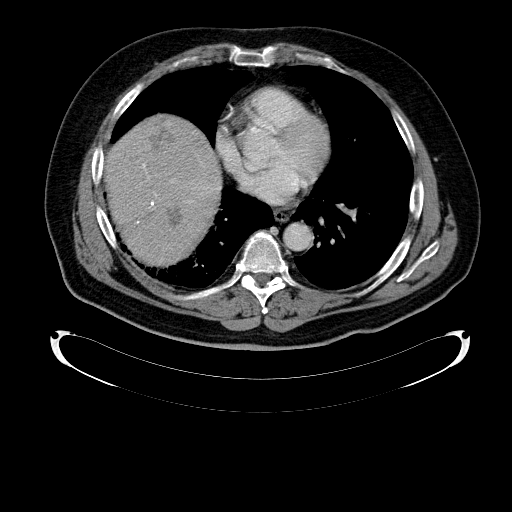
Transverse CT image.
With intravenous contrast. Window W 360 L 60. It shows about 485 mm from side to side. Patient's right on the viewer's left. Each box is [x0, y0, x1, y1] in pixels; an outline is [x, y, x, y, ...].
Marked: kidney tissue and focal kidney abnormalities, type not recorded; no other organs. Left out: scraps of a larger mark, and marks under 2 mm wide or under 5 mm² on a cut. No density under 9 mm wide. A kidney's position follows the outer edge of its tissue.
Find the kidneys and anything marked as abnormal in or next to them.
The slice lies above the level of the kidneys, by about 10 cm; no kidney tissue is cut.